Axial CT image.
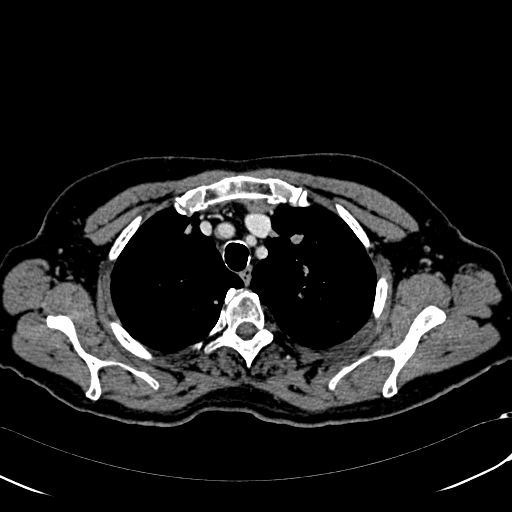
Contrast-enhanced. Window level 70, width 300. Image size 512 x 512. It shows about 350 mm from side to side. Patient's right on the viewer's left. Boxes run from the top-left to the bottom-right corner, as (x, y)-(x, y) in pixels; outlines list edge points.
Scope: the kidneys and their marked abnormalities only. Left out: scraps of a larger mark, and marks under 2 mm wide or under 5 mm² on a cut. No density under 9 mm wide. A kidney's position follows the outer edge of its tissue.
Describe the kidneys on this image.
The slice lies above the level of the kidneys, by about 23 cm; no kidney tissue is cut.